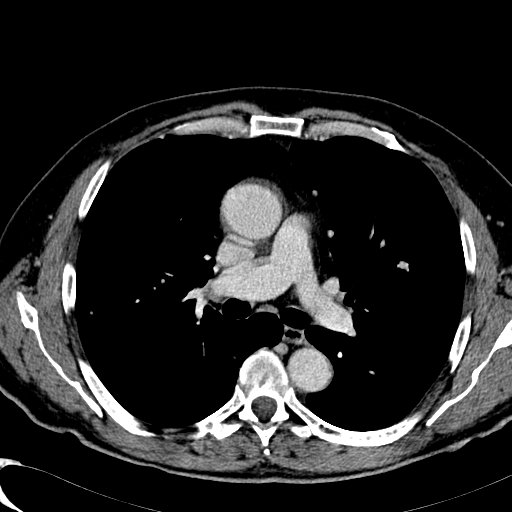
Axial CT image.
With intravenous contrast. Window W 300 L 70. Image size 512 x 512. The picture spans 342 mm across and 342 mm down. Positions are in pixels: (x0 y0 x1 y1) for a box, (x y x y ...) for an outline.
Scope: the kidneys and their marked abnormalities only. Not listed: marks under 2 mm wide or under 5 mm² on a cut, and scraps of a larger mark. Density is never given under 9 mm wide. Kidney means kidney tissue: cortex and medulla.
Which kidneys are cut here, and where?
The slice lies above the level of the kidneys, by roughly 15 cm; no kidney tissue is cut.
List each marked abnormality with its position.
None.